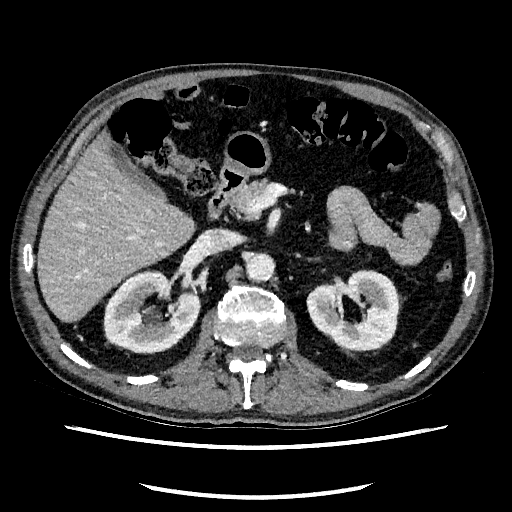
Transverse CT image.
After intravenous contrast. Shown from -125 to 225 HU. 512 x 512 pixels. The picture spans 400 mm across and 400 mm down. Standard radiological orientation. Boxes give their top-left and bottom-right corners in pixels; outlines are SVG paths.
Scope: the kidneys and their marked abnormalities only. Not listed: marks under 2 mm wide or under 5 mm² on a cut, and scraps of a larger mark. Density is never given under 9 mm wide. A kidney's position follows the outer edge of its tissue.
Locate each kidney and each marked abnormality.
The right renal parenchyma is at x1=103 y1=271 x2=202 y2=355, at the level of its middle third. Left kidney tissue: x1=305 y1=268 x2=401 y2=353.
No abnormality is recorded in either kidney on this cut.